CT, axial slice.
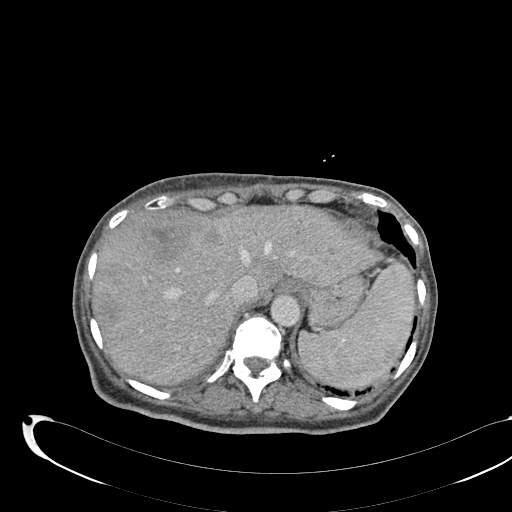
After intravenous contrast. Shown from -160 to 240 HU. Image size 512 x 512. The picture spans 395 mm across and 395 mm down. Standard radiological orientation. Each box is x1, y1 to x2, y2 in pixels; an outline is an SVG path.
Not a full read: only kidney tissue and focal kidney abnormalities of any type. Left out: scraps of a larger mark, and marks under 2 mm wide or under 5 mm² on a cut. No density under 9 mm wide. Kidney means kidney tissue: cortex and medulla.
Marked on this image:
The slice lies above the level of the kidneys, by less than 3 cm; no kidney tissue is cut.